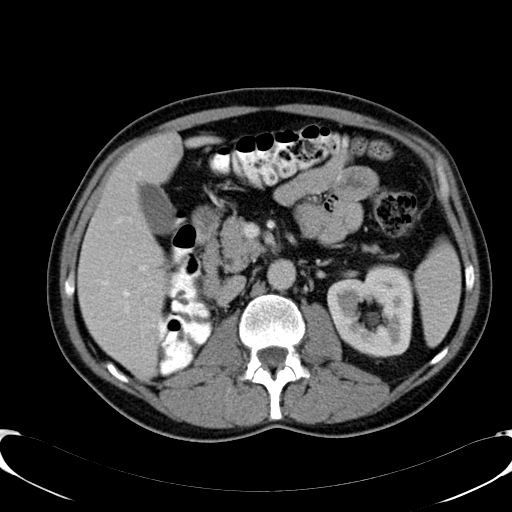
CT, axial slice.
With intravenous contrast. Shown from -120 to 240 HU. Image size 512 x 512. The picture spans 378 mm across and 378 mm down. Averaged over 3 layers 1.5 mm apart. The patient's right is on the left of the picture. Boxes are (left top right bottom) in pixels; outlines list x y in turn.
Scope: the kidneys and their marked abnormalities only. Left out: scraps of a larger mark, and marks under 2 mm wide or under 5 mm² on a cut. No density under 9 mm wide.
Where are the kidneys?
The right kidney is absent. Left kidney (325 263 415 358).
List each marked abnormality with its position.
None to list on this cut.